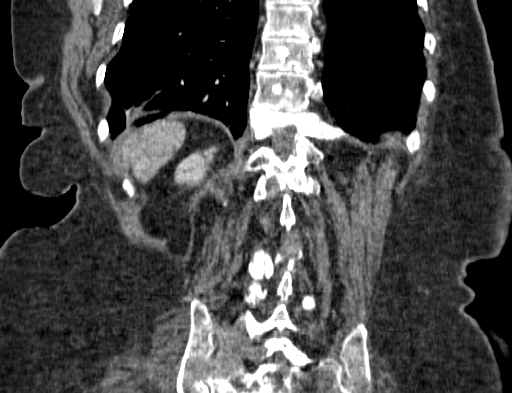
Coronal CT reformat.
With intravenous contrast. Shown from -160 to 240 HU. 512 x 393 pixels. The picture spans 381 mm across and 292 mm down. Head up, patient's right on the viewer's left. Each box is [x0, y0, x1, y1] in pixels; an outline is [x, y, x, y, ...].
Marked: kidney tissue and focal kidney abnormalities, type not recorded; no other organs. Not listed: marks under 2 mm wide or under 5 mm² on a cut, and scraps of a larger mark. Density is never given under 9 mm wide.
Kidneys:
The right renal parenchyma is at [172, 145, 218, 188]. The left kidney is not seen on this cut.
No lesion is recorded in the right kidney on this cut.